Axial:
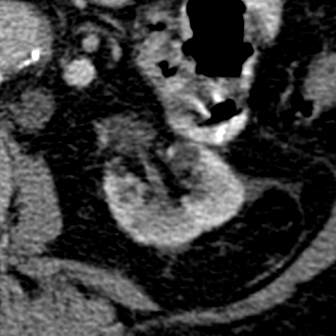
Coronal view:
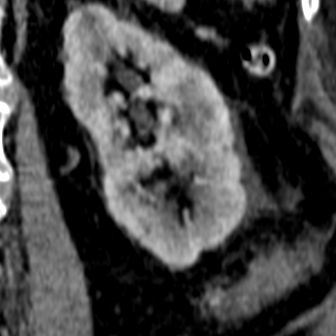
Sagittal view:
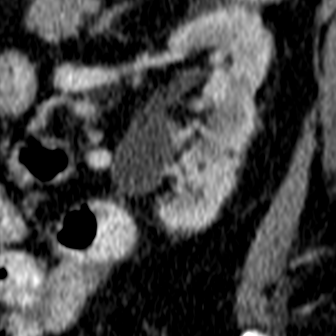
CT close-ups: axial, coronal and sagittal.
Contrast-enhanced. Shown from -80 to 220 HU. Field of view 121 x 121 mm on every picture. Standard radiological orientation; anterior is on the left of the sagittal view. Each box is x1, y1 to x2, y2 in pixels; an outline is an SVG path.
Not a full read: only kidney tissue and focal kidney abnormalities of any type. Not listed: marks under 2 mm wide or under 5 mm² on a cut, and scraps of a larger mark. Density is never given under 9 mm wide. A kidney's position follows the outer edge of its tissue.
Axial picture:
Left kidney tissue: outline M198 145L222 157L232 173L238 177L243 189V203L236 219L223 226L209 229L206 233L197 236L191 240L189 244L182 247L168 249L166 247H154L149 244H140L138 240L127 233L126 230L113 219L109 203L104 199V194L102 192L104 176L109 173L117 177H123L125 173L128 175H133L139 181L144 182L149 189L150 197L167 200L169 202H178L184 197H190L194 190L196 179L193 172L188 170V167L198 162V150L196 147Z.
Lesion of the left kidney, anteromedial part, 8 x 6 mm, at x1=104 y1=156 x2=126 y2=179. 8 x 7 mm lesion of the left kidney, medial part, at x1=113 y1=182 x2=140 y2=206. Lesion of the left kidney, anterior part, 11 x 10 mm, at x1=171 y1=142 x2=200 y2=170; average density 10 HU, close to water in density, hypodense to the adjacent parenchyma (100 HU).
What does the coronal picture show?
Left kidney tissue: outline M90 3L108 5L115 12L120 13L129 20L135 21L140 27L147 30L154 37L163 39L193 63L200 64L211 76L217 88L225 98L230 119L234 127L233 150L240 167V180L242 190L246 198V211L238 225V228L231 234L225 244L223 246L216 247L211 251H207L191 266L188 271H171L155 256L151 255L144 247L140 246L121 227L120 224L114 220L102 194V166L97 149L94 146L89 132L77 119L76 114L71 110L68 103L65 84L68 56L64 49V26L72 6Z.
Lesion of the left kidney, at x1=58 y1=49 x2=70 y2=64; under 5 mm on this cut. Left renal lesion, upper pole, at x1=79 y1=10 x2=102 y2=24. Lesion of the left kidney, medial part, 6 x 5 mm, at x1=117 y1=182 x2=139 y2=199. The left kidney has a lesion of 8 x 5 mm, lateral part, at x1=231 y1=132 x2=248 y2=157.
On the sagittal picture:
Left kidney tissue: outline M220 5H237L251 12H258L263 24L267 27L271 36V58L269 67L255 99L256 108L258 111V123L255 133L243 145L246 149L239 164L235 186L231 195L225 200L220 214L205 229L199 230L195 233H173L160 221L158 206L162 202L163 198L172 196L174 194V190L182 186H185V194L187 196H200L202 194L200 190L194 189L186 183L182 167V152L196 135L199 125L207 118V112L204 108V90L211 81L213 69L224 63H228L231 60L222 51L209 46L190 55H170L167 53L168 40L171 34L182 22L189 20L198 13L205 12Z.
Lesion of the left kidney, 7 x 4 mm, at x1=183 y1=183 x2=205 y2=199. Lesion of the left kidney, at x1=196 y1=161 x2=208 y2=173; under 5 mm on this cut. Left renal lesion, at x1=224 y1=145 x2=237 y2=161; smaller than 5 mm in this plane.
Axial x1=113 y1=182 x2=140 y2=206, coronal x1=117 y1=182 x2=139 y2=199 and sagittal x1=183 y1=183 x2=205 y2=199 show the same lesion: left kidney, medial part, at the junction of the lower pole and interpolar region, transverse 8 mm, AP 7 mm, craniocaudal 5 mm.